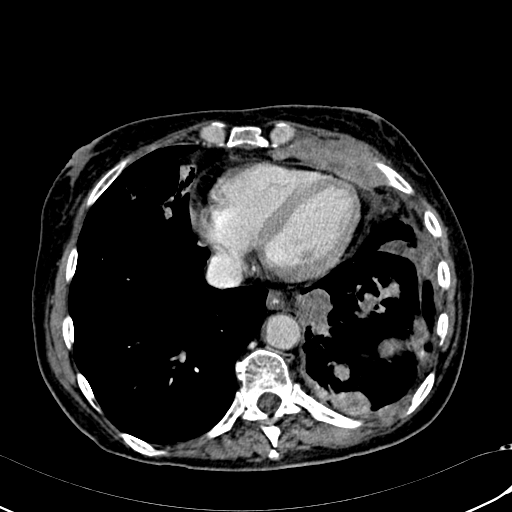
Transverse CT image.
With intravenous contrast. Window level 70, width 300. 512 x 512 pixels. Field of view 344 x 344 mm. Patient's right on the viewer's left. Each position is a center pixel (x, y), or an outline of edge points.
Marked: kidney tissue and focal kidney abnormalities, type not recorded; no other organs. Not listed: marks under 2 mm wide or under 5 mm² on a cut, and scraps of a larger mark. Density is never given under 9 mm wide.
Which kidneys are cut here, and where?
This slice is about 6 cm above the level of the kidneys and shows no kidney.
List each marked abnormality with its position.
None.